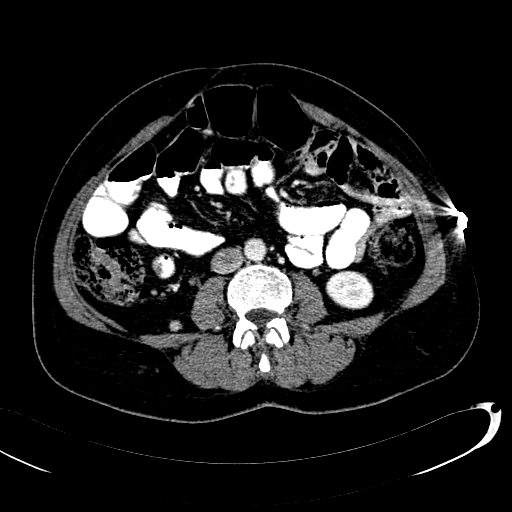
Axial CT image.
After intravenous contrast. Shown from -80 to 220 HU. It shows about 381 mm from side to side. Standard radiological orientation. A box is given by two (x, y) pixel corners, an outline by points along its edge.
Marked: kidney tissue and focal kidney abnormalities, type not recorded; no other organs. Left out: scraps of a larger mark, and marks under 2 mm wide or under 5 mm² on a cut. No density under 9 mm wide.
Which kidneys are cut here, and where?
No right kidney on this image. The left renal parenchyma is at (325, 269)-(376, 310), cut through its lower pole.
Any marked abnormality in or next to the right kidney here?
No.
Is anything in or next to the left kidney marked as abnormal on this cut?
No. No focal abnormality is marked in the left kidney on this image.